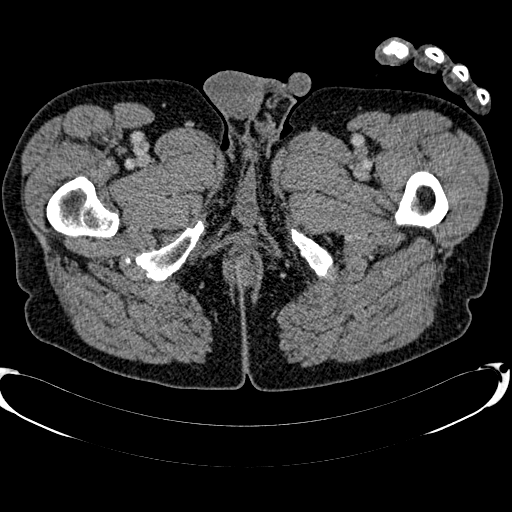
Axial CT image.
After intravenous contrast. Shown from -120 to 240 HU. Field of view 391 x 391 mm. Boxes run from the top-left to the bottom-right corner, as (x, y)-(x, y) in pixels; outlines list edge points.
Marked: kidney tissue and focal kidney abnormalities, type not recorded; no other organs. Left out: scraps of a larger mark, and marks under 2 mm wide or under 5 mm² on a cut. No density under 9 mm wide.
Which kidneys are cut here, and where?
No kidney is on this slice, which lies about 24 cm below the level of the kidneys.
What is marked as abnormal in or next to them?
None.